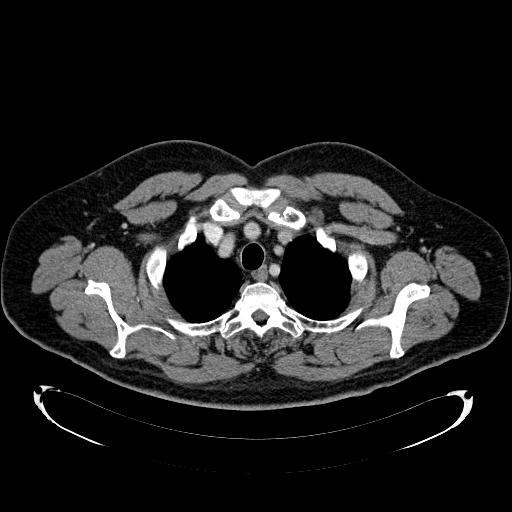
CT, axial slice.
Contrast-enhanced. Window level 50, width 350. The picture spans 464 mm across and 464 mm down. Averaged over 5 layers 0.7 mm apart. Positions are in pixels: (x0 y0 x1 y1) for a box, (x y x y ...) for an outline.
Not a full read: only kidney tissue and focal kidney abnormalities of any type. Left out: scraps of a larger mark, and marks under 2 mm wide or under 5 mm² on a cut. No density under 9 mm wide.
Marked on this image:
No kidney is on this slice, which lies roughly 25 cm above the level of the kidneys.